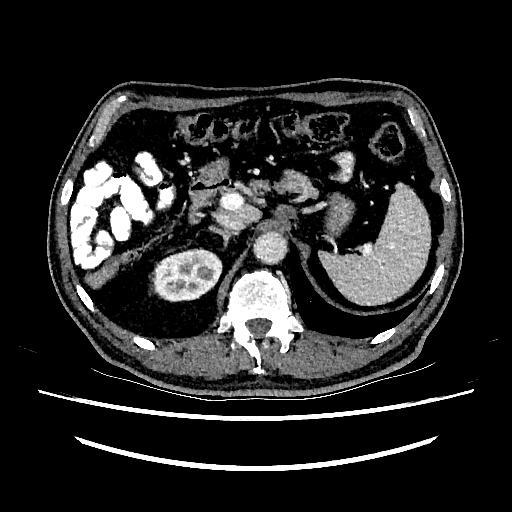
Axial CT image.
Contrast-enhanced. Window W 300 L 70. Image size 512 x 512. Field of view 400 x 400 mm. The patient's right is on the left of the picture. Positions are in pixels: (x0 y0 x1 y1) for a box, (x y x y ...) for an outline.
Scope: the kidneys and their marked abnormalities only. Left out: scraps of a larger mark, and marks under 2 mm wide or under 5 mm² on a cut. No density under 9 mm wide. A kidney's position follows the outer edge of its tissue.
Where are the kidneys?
Right kidney (153 246 225 304); the slice crosses its upper pole. No left kidney on this image.
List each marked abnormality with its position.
No focal abnormality is recorded in the right kidney on this cut.